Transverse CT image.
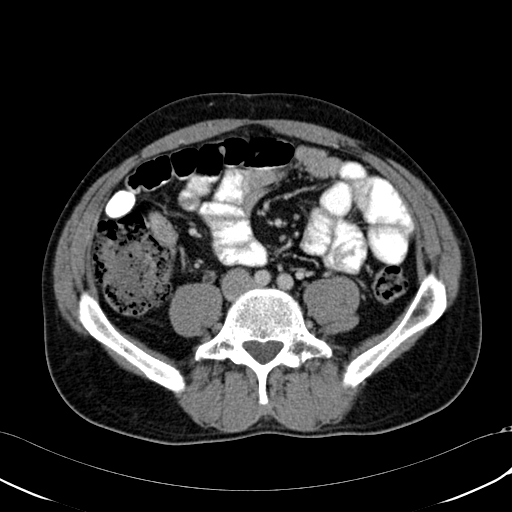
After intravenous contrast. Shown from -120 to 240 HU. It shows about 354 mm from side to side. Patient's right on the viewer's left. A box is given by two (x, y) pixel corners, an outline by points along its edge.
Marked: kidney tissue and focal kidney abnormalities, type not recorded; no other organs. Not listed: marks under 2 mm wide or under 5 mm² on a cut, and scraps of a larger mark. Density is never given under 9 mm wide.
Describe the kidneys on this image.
No kidney is on this slice, which lies about 3 cm below the level of the kidneys.